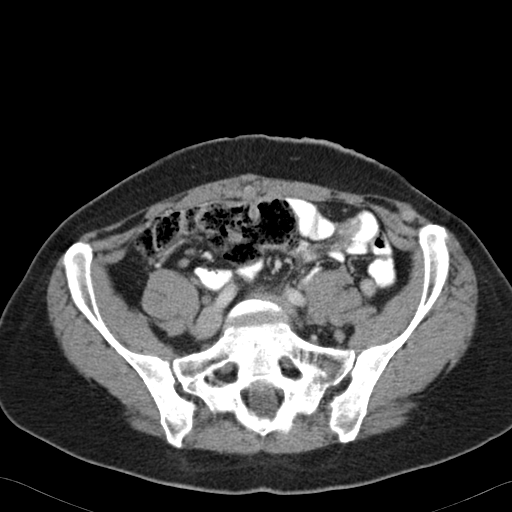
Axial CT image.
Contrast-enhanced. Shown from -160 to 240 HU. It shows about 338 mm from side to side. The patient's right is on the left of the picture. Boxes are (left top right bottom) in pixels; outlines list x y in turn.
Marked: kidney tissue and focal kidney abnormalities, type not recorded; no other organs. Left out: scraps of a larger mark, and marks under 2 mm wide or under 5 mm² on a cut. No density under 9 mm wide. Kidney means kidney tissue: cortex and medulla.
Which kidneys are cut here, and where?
This slice is about 6 cm below the level of the kidneys and shows no kidney.
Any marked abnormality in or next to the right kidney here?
No.
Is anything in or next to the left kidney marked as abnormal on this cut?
No.